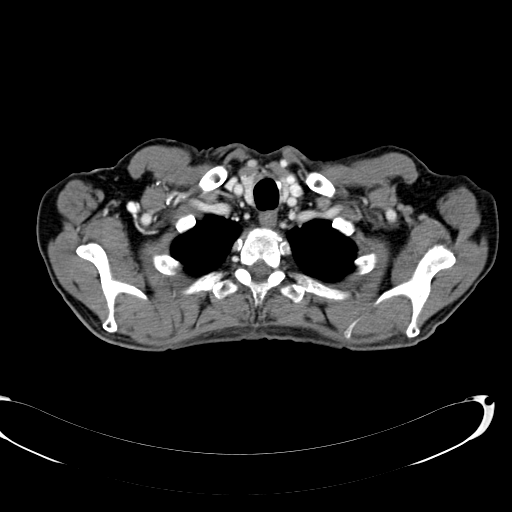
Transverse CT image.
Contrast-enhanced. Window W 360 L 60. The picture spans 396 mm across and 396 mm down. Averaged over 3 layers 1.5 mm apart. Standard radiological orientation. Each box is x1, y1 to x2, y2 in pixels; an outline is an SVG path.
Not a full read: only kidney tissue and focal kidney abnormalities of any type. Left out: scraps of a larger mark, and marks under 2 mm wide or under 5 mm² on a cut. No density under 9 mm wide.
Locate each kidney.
This slice is about 25 cm above the level of the kidney and shows no kidney.
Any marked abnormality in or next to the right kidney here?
No.
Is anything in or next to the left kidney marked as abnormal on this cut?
No.